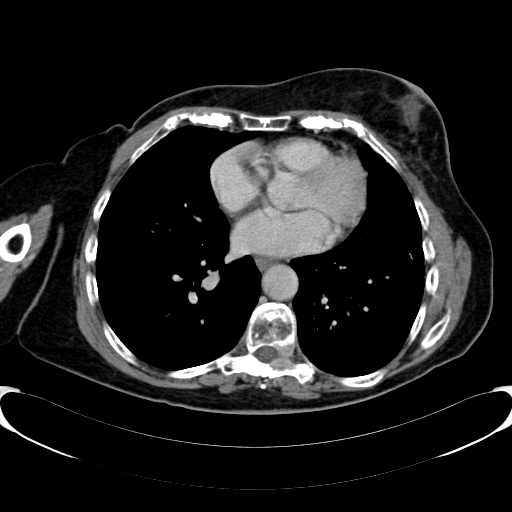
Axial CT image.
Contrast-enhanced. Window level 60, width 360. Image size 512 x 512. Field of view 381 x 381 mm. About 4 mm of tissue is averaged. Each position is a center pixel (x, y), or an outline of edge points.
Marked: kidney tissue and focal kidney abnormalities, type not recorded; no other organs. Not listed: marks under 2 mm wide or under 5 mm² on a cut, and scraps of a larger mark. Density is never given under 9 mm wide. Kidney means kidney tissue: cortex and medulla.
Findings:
The slice lies above the level of the kidneys, by roughly 6 cm; no kidney tissue is cut.